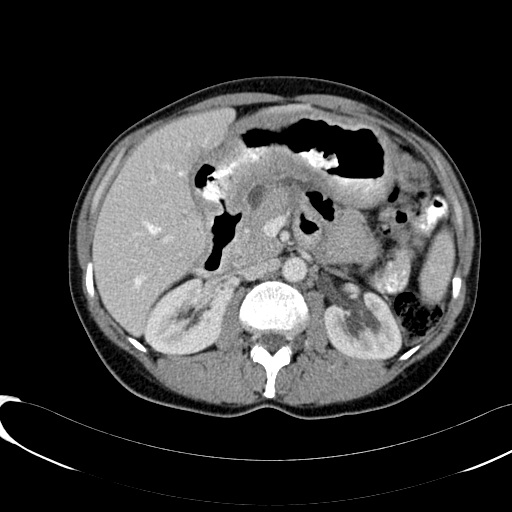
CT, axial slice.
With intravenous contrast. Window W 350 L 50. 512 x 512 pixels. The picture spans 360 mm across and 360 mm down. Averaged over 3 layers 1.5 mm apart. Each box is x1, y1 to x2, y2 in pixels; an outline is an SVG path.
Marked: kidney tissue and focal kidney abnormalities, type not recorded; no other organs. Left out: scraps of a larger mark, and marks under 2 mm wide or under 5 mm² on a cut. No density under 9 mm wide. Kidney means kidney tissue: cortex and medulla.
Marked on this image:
Right kidney tissue: x1=142 y1=277 x2=233 y2=356; the slice crosses its mid portion. The left renal parenchyma is at x1=323 y1=290 x2=404 y2=363, cut through its mid portion.
No focal abnormality is recorded in the left kidney on this cut.